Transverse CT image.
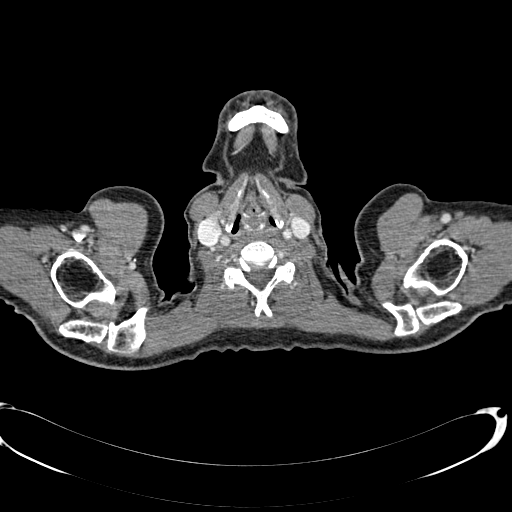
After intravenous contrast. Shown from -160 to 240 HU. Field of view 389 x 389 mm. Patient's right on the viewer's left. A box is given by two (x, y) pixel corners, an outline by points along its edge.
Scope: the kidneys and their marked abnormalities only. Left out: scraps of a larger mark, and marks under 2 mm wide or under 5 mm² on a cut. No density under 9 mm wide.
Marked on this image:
This slice is roughly 31 cm above the level of the kidney and shows no kidney.